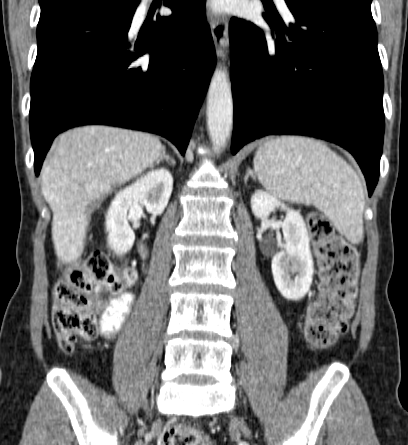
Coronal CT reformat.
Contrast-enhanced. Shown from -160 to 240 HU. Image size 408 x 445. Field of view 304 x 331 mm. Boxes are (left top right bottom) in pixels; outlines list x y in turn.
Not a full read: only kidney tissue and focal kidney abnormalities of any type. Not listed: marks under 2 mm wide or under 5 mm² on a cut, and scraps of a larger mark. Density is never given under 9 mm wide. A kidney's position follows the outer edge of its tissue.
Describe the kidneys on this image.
Right kidney tissue: outline (161 169 168 171 173 178 173 187 166 208 157 216 149 214 148 211 141 204 139 204 129 209 126 214 129 216 129 223 134 232 134 240 130 250 124 256 120 256 110 246 109 235 106 230 110 206 118 192 128 187 138 179 140 179 143 175 147 175 150 171 159 171). Left kidney tissue: outline (259 191 268 192 287 208 290 208 298 212 302 216 302 219 307 226 307 230 309 232 309 245 311 256 313 259 314 272 313 280 311 282 309 290 305 296 303 296 299 300 289 300 279 292 279 289 275 284 273 270 271 268 271 261 275 253 283 248 283 244 285 242 285 239 282 236 282 224 283 217 286 214 286 213 282 208 276 208 273 212 270 213 270 215 267 218 263 220 257 218 252 211 251 200 252 196).
No focal abnormality is marked in either kidney on this image.